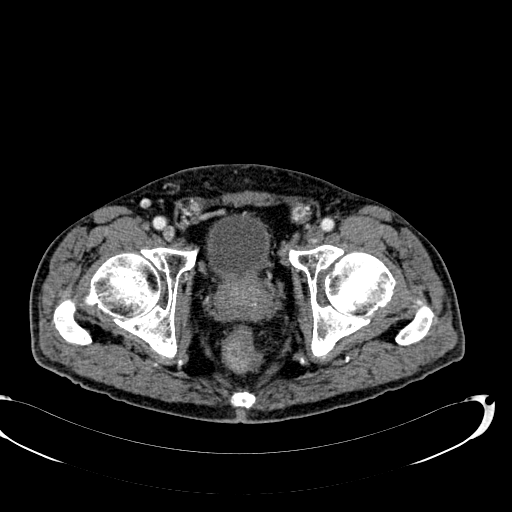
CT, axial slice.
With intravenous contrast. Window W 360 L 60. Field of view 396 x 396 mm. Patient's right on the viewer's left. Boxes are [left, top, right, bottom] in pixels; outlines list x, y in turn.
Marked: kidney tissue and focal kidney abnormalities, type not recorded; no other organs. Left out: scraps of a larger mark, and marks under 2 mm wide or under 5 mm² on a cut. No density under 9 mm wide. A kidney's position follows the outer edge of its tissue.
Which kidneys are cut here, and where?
The slice lies below the level of the kidney, by roughly 17 cm; no kidney tissue is cut.
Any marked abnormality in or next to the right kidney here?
No.
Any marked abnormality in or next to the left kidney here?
No.